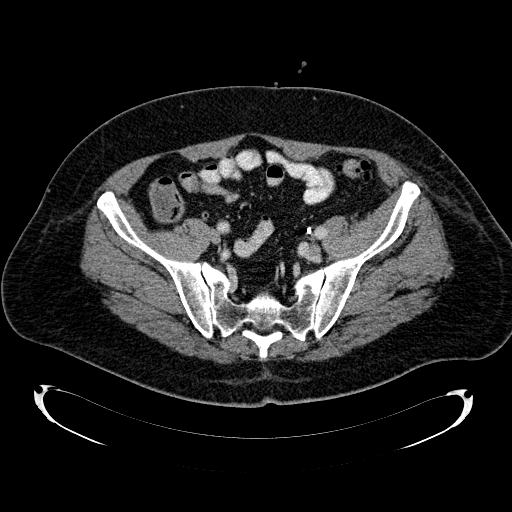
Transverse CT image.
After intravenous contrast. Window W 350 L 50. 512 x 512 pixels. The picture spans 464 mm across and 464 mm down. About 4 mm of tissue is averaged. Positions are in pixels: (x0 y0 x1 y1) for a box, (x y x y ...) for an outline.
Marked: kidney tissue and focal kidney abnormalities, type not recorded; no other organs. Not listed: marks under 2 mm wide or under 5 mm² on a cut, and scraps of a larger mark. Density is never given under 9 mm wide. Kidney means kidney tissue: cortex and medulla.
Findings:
The slice lies below the level of the kidneys, by about 11 cm; no kidney tissue is cut.